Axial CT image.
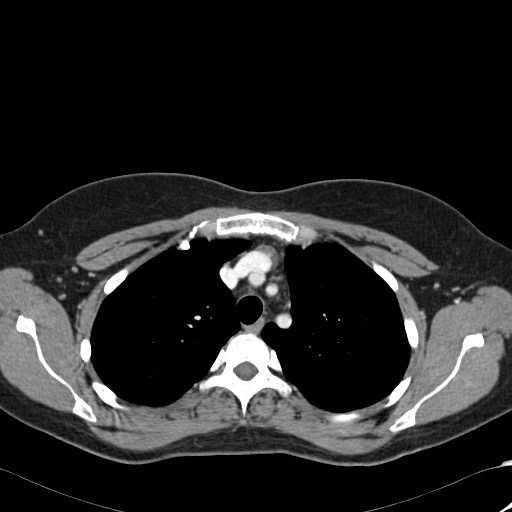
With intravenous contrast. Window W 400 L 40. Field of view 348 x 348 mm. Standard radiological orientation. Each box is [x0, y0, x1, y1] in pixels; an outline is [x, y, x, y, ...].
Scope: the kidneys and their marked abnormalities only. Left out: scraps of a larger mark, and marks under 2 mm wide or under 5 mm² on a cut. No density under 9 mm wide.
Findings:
No kidney is on this slice, which lies about 20 cm above the level of the kidneys.